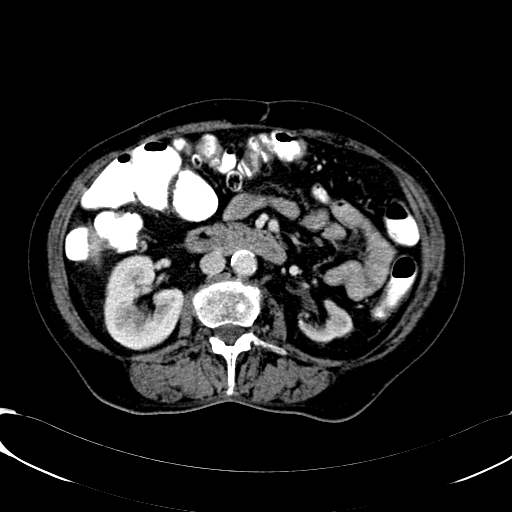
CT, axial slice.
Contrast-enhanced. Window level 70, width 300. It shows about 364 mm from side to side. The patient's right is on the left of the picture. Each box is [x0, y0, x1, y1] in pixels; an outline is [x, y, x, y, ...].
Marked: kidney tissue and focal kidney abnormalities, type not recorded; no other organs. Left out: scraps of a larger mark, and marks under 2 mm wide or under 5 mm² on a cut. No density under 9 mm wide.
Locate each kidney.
The right renal parenchyma is at [102, 256, 186, 351]. Left kidney tissue: [297, 298, 354, 344], cut through its interpolar region.
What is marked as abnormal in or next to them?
No focal abnormality is marked in either kidney on this image.